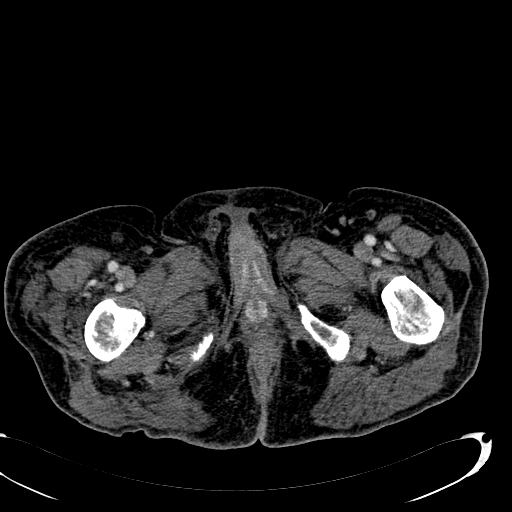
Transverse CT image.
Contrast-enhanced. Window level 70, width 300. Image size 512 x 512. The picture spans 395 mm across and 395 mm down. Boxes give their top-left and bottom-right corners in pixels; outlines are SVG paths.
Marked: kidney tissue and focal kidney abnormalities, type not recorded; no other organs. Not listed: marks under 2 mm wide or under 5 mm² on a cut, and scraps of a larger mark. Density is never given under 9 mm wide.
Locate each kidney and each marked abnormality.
This slice is about 18 cm below the level of the kidneys and shows no kidney.